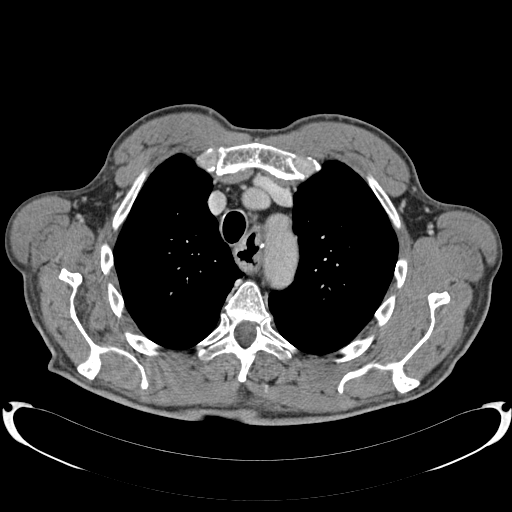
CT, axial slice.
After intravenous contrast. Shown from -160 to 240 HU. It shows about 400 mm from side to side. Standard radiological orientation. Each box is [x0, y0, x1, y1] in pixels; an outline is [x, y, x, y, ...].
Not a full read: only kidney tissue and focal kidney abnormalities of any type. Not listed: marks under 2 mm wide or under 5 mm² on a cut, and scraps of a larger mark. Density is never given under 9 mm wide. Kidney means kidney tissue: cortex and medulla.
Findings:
This slice is roughly 16 cm above the level of the kidneys and shows no kidney.